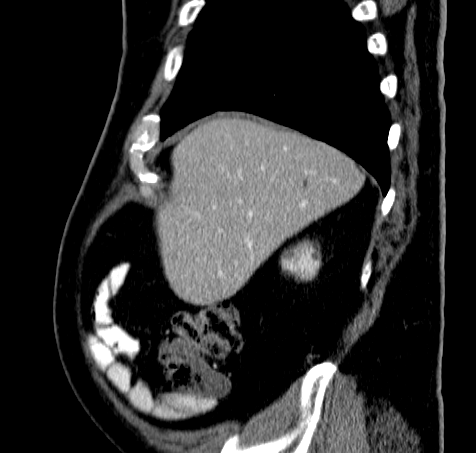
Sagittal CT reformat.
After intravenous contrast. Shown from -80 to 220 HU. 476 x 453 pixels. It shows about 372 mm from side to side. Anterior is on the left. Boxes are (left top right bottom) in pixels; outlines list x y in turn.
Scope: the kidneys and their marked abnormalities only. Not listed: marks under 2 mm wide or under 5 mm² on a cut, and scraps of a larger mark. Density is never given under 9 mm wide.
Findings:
Right kidney tissue: outline (304 242 309 242 315 247 317 253 314 253 312 255 312 257 316 261 319 261 318 271 315 277 311 280 293 277 290 271 284 270 282 262 283 256 289 250 300 246).
- 5 by 4 mm lesion of the right kidney, anterior lower pole, at (284 270 292 277).
- 7 by 6 mm lesion of the right kidney, posterior part, at (310 252 320 262).